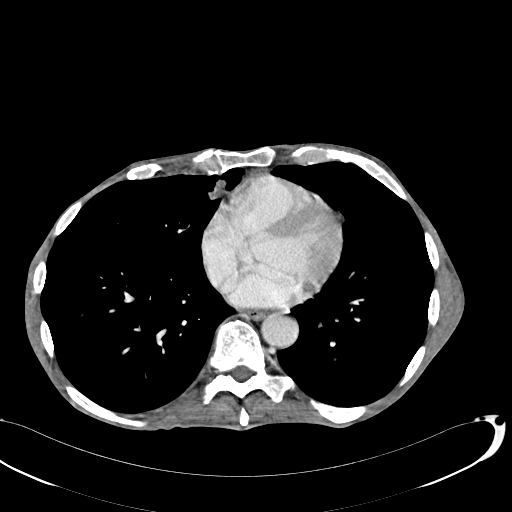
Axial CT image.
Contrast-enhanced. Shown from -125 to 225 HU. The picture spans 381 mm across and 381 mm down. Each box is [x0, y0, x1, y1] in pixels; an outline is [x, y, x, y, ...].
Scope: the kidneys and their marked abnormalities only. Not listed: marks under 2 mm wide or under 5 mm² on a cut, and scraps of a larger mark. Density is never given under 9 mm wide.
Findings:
The slice lies above the level of the kidney, by roughly 14 cm; no kidney tissue is cut.